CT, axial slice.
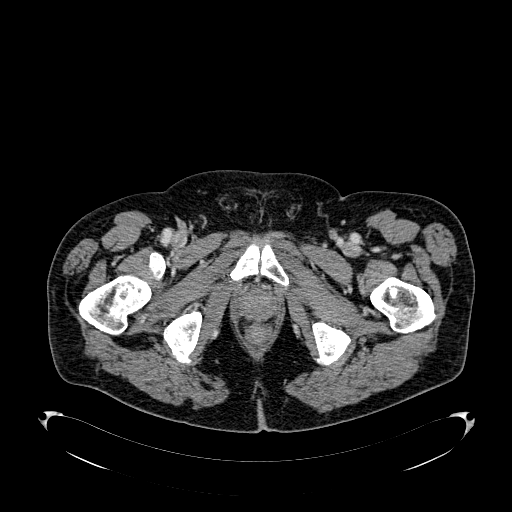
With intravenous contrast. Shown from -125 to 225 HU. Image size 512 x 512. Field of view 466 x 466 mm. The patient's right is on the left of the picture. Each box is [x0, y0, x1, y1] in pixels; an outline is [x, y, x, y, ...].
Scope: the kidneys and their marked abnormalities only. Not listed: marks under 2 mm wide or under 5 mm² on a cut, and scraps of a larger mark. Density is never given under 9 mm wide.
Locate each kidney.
No kidney is on this slice, which lies about 24 cm below the level of the kidneys.
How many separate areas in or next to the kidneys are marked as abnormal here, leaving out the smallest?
None.